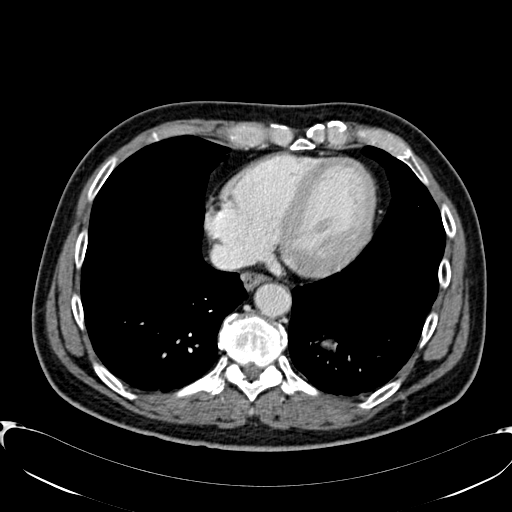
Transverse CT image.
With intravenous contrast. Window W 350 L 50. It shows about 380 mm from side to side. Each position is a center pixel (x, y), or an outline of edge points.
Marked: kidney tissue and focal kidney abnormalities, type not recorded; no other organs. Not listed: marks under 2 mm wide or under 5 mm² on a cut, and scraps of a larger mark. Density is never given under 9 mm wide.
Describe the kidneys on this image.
This slice is about 7 cm above the level of the kidney and shows no kidney.